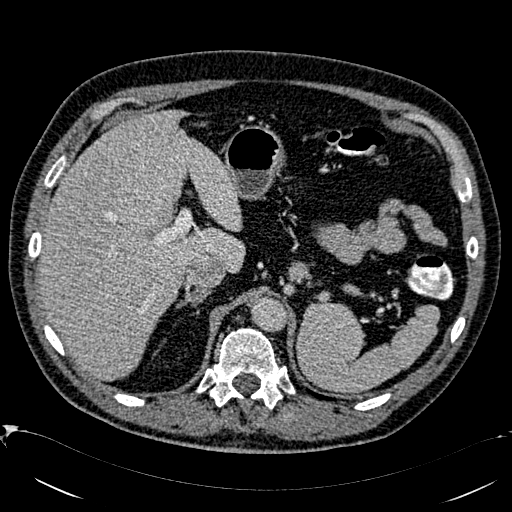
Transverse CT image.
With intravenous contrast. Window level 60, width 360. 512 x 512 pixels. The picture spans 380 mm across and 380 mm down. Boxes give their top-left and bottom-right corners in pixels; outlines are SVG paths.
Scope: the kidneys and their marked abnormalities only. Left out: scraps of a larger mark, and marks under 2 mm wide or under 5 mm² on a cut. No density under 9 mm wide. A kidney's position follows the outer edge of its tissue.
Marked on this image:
The slice lies above the level of the kidney, by less than 3 cm; no kidney tissue is cut.